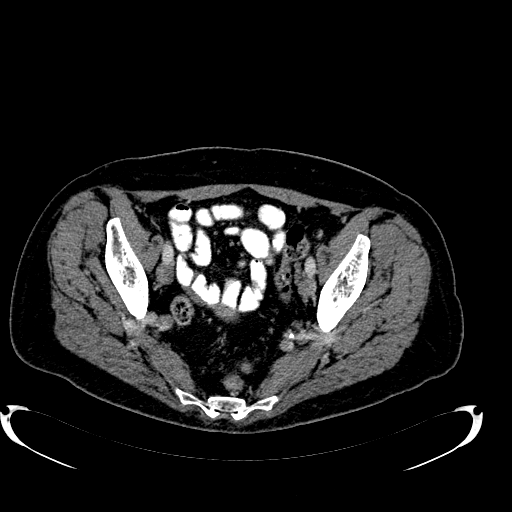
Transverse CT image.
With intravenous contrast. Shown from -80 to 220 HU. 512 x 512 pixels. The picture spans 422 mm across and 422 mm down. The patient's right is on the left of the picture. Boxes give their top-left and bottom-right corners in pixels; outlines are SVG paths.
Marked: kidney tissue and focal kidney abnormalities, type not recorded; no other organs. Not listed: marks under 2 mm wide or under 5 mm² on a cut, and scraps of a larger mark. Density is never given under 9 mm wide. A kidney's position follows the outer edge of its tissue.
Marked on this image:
This slice is about 13 cm below the level of the kidneys and shows no kidney.